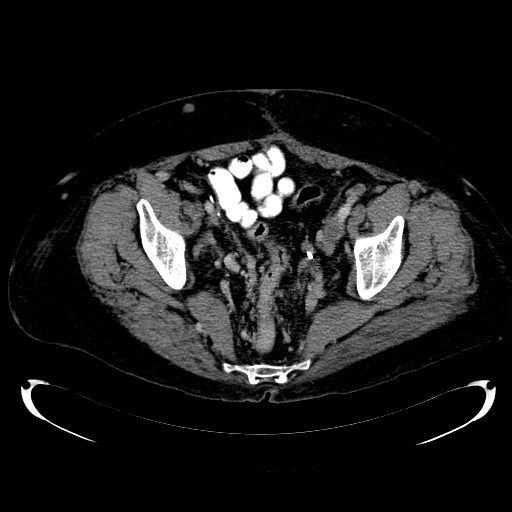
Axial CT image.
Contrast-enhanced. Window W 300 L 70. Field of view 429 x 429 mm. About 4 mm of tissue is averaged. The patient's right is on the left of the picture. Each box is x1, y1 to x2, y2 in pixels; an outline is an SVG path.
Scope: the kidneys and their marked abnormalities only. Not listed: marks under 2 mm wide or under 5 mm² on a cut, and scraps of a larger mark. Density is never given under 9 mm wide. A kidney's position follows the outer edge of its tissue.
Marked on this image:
This slice is about 13 cm below the level of the kidney and shows no kidney.